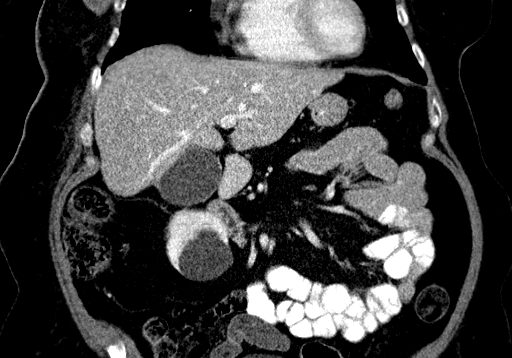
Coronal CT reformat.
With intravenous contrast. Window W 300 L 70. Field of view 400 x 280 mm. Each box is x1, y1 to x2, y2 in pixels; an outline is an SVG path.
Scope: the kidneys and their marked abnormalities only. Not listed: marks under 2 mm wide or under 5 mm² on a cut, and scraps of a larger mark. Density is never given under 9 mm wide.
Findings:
Right kidney tissue: outline M195 213H205L217 218L226 227L228 231V242L230 248L217 235L209 232L201 233L192 238L180 252L179 270L170 262L168 254L167 246L169 240V226L175 217L183 214Z. The left kidney is not seen on this cut.
Lesion of the right kidney, medial part, 43 mm, outline M203 232L214 233L224 241L232 252V263L226 270L216 277L206 281H199L190 278L182 273L179 268V252L192 237Z; about 5 HU inside, darker than the nearby kidney tissue (about 160 HU).